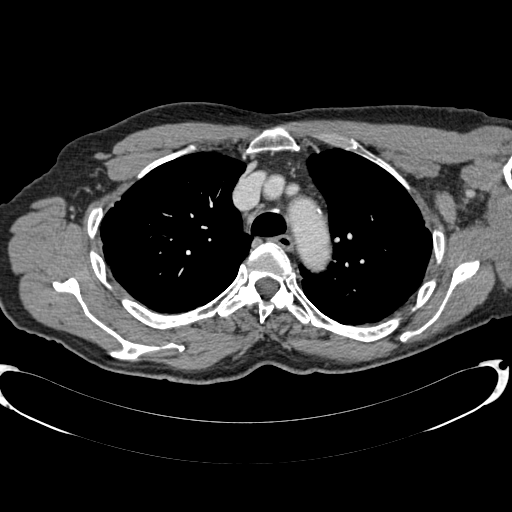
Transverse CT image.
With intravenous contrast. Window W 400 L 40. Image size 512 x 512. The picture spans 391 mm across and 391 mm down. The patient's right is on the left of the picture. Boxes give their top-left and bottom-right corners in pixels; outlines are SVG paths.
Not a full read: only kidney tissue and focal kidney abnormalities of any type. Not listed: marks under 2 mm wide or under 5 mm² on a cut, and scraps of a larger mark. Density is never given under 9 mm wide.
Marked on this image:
The slice lies above the level of the kidneys, by about 22 cm; no kidney tissue is cut.